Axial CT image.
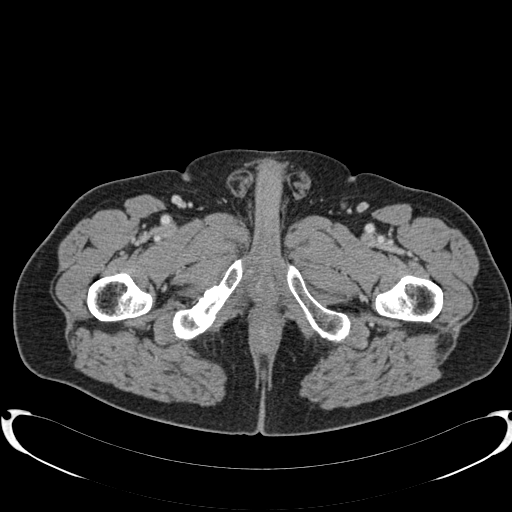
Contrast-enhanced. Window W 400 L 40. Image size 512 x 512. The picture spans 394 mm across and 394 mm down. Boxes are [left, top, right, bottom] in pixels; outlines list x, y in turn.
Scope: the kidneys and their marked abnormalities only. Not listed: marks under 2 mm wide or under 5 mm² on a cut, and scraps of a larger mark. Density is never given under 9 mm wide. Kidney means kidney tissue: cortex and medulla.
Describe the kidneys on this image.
This slice is roughly 23 cm below the level of the kidneys and shows no kidney.